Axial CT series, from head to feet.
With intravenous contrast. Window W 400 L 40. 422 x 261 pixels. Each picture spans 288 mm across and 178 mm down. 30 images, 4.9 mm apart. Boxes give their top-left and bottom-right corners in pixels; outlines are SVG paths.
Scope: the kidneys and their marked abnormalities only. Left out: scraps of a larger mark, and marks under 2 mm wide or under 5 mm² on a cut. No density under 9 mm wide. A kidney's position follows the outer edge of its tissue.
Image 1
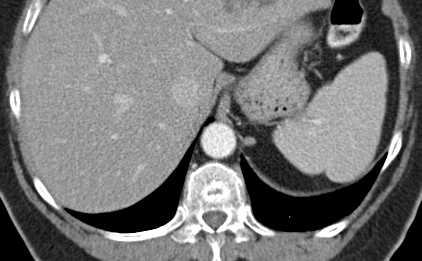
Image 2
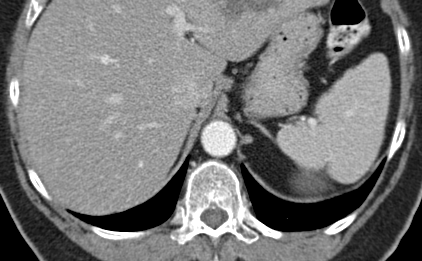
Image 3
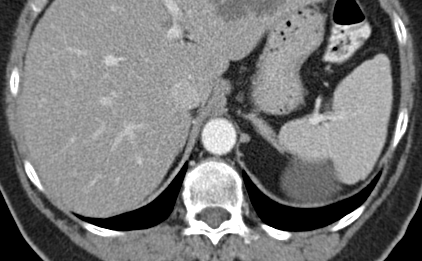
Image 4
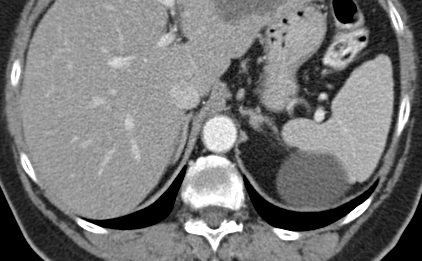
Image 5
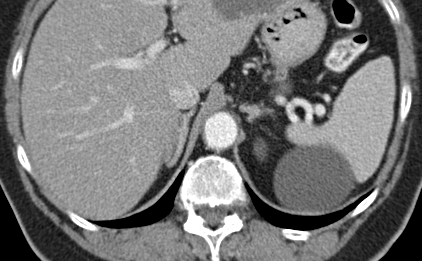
A focal abnormality on the left continues beyond image 5.
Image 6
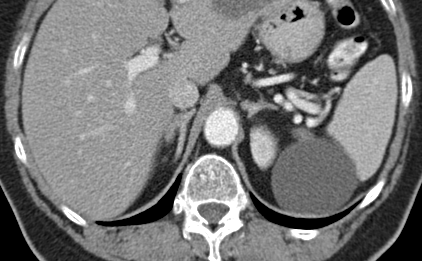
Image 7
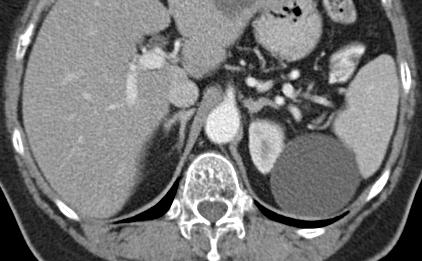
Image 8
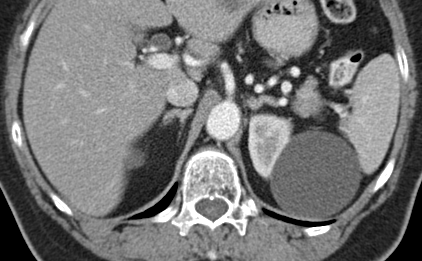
Left kidney: first seen on image 6. Right kidney: first seen on image 8. Image 6: left kidney x1=249 y1=128 x2=276 y2=169. The left kidney shows a focal abnormality that goes on past image 8.
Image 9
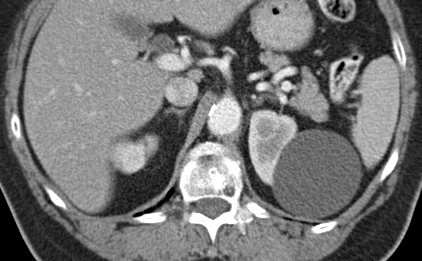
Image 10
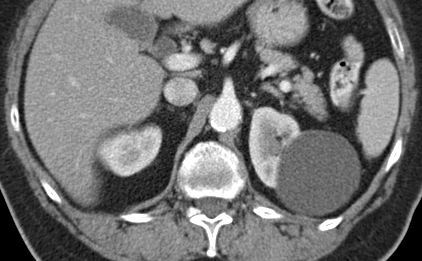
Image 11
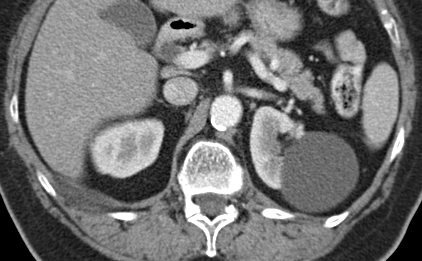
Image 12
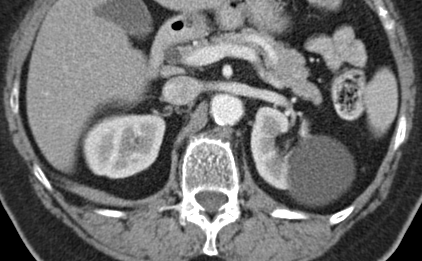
On image 11, right kidney x1=89 y1=118 x2=166 y2=180 and left kidney outline M261 107L275 108L278 111L286 114L291 120V129L295 126H304L302 128L305 129L304 130L308 134L299 139H295L294 137H290L294 136L290 135L294 133V132L280 131L277 134L278 135L274 136H277V142L279 144L280 150L286 152L287 154L281 168V180L283 187V190L280 191L275 188H270V186L260 178L255 168L250 152V130L252 128L253 116L257 109Z. A focal abnormality on the left continues beyond image 12.
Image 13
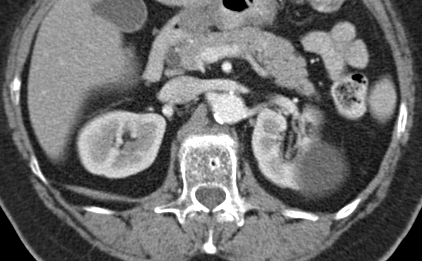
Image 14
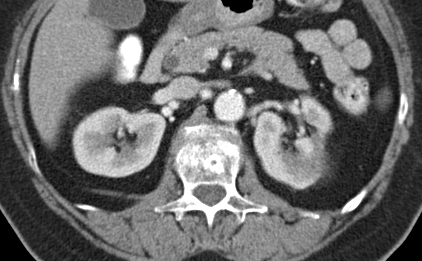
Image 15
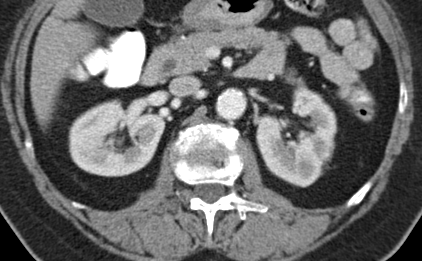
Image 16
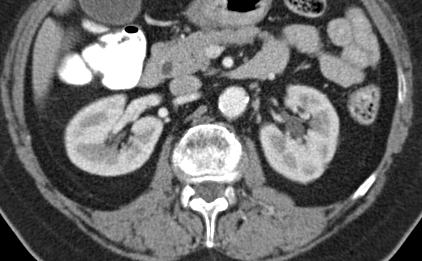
Image 16: right kidney x1=64 y1=93 x2=165 y2=178 and left kidney x1=258 y1=84 x2=341 y2=185. The left kidney has a focal abnormality of 64 x 58 mm, on images 2 to 14, widest on image 9 at outline M313 129L320 131H333L344 137L356 151L360 166L359 189L341 211L328 217H303L297 214H291L282 208L272 193V175L282 149L300 132L309 131Z; attenuation near 5 HU, near water density.
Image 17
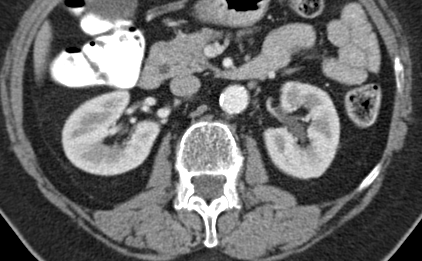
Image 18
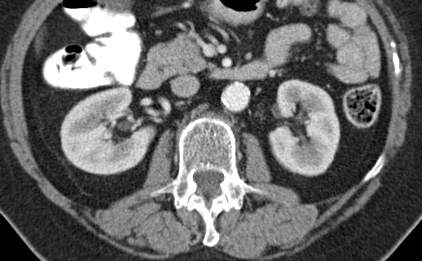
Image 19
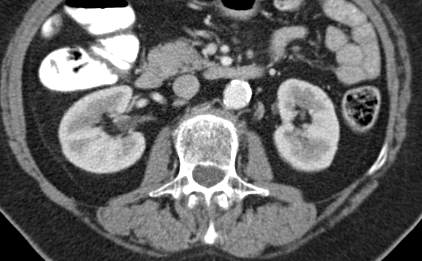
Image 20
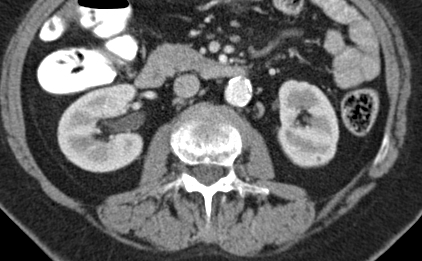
Image 18: right kidney x1=60 y1=86 x2=156 y2=177 and left kidney x1=268 y1=77 x2=342 y2=178. Focal abnormality of the left kidney, 5 x 5 mm, seen on image 20, x1=315 y1=156 x2=322 y2=162. The left kidney has a focal abnormality of 6 x 4 mm, seen from image 19 to 20; on image 19 it is at x1=282 y1=130 x2=294 y2=138.
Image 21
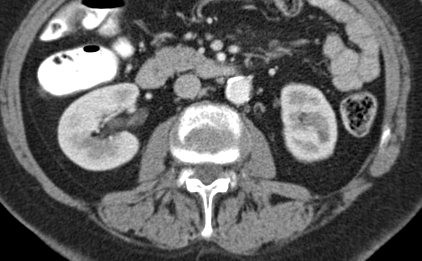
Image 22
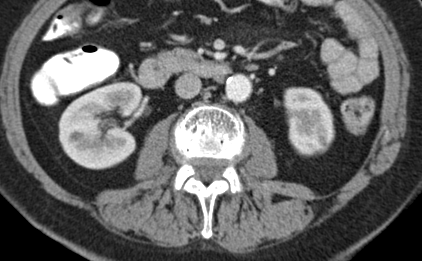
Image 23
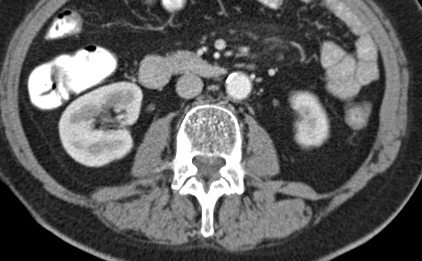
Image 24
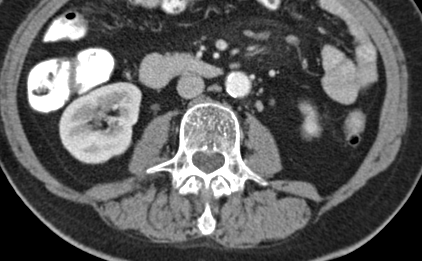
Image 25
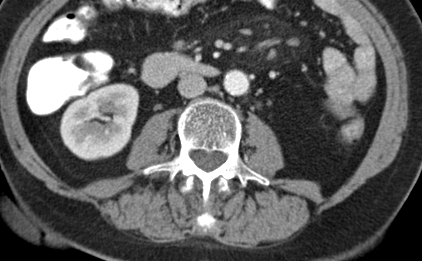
Image 21: right kidney x1=55 y1=81 x2=141 y2=172 and left kidney x1=278 y1=81 x2=339 y2=163. 8 x 6 mm focal abnormality of the right kidney, lateral part, at the junction of the lower third and middle third, seen on image 22, x1=69 y1=130 x2=83 y2=141. Focal abnormality of the left kidney, 10 x 8 mm, on images 21 to 22, widest on image 21 at x1=316 y1=130 x2=331 y2=144. The left kidney ends on image 24.
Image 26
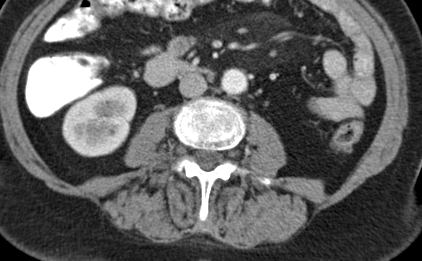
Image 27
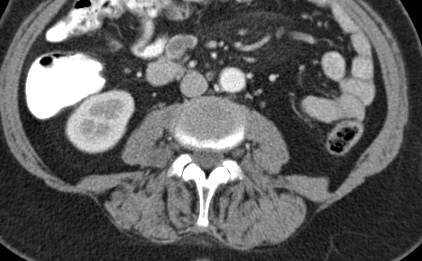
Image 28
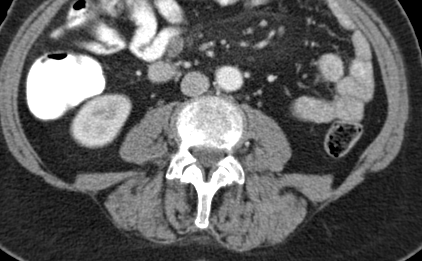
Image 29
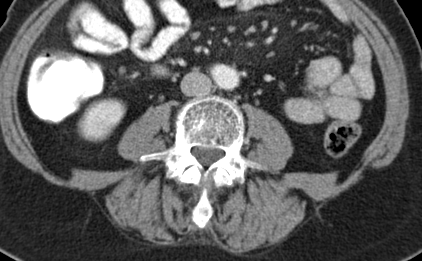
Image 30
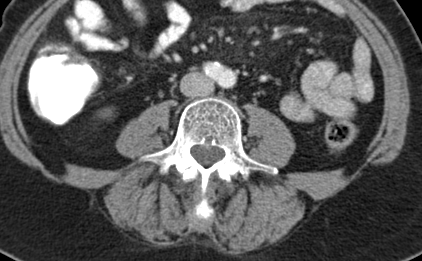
Image 27: right kidney x1=64 y1=89 x2=136 y2=154. Focal abnormality of the right kidney, lower third, 6 x 5 mm, on image 26 at x1=109 y1=129 x2=116 y2=136. The right kidney ends on image 29.
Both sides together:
The right kidney measures about 11.5 cm from pole to pole (tissue volume about 180 mL), with two marked focal abnormalities seen on these images.
The left kidney has about 120 mL of tissue and four marked focal abnormalities seen on these images.